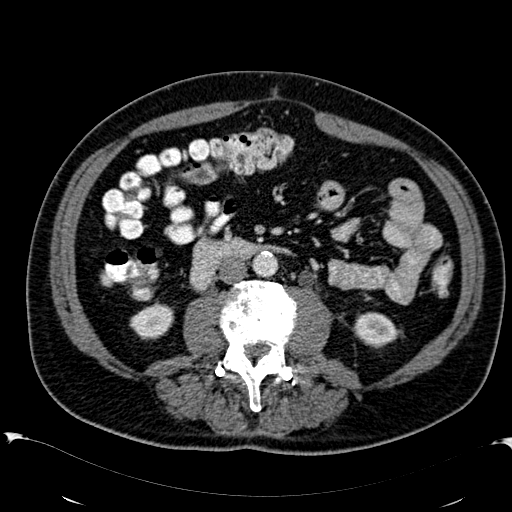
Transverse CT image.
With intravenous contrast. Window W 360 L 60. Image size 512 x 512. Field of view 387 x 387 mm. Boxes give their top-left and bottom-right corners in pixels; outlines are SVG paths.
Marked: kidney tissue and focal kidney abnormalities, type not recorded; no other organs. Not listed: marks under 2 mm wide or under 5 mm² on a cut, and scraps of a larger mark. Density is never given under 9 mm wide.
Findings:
The right renal parenchyma is at x1=128 y1=302 x2=176 y2=339, cut through its lower third. Left kidney tissue: x1=351 y1=310 x2=402 y2=350, at the level of its lower third.
No focal abnormality is marked in either kidney on this image.